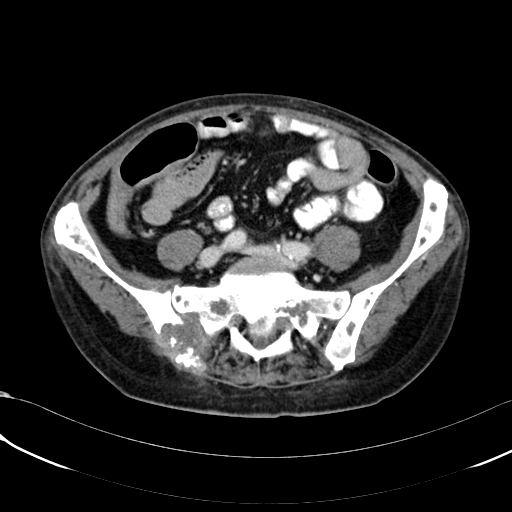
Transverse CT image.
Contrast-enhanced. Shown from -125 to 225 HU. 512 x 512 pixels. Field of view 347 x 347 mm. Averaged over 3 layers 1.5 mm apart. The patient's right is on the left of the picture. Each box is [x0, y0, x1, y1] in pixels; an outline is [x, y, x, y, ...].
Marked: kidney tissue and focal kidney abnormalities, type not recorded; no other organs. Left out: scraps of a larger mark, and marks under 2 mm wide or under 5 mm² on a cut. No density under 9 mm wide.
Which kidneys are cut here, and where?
This slice is about 4 cm below the level of the kidneys and shows no kidney.
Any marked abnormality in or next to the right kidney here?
No.
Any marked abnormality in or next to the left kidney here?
No.